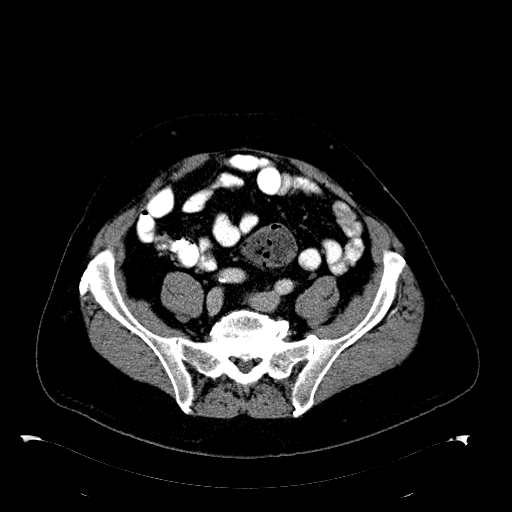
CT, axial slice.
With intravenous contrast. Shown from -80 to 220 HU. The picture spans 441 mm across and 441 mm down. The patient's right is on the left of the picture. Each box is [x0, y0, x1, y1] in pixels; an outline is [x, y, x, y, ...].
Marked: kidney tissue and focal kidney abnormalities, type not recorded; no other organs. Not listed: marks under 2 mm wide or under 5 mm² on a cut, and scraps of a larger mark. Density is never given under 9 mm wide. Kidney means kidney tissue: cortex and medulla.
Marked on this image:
This slice is about 9 cm below the level of the kidneys and shows no kidney.